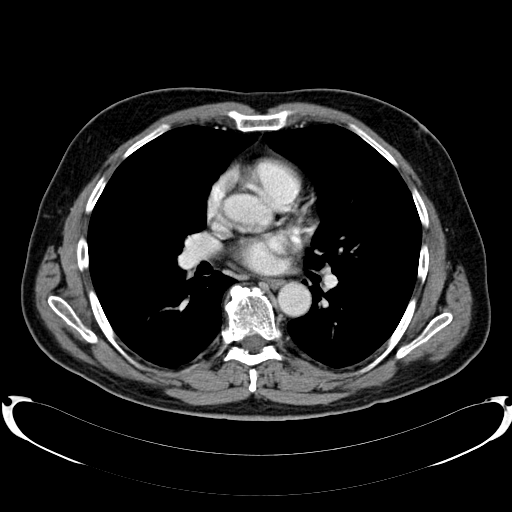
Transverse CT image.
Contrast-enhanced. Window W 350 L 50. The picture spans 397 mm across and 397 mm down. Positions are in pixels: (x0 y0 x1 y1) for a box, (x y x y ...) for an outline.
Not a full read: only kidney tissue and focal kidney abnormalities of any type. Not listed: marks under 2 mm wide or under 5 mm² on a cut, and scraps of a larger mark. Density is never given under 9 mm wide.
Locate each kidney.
The slice lies above the level of the kidneys, by roughly 15 cm; no kidney tissue is cut.
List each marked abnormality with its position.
None.